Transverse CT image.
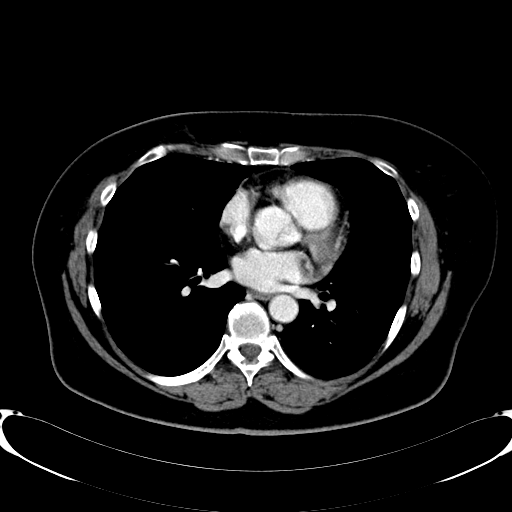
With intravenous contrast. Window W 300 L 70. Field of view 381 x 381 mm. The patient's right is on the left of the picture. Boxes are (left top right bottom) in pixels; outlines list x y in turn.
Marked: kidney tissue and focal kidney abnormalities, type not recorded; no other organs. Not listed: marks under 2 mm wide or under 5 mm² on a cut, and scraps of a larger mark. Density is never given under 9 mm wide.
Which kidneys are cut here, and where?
No kidney is on this slice, which lies roughly 12 cm above the level of the kidneys.
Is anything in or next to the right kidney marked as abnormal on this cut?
No.
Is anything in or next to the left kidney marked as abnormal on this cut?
No.